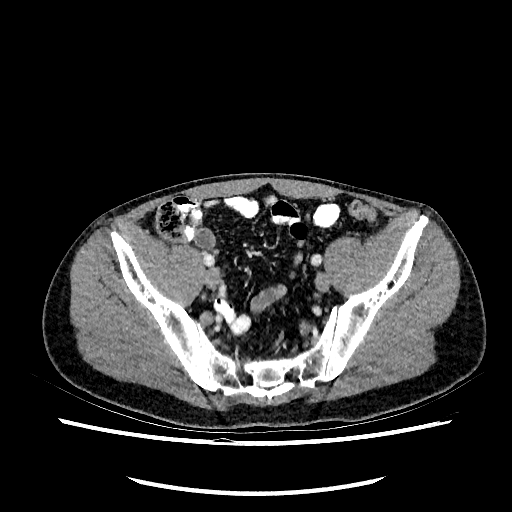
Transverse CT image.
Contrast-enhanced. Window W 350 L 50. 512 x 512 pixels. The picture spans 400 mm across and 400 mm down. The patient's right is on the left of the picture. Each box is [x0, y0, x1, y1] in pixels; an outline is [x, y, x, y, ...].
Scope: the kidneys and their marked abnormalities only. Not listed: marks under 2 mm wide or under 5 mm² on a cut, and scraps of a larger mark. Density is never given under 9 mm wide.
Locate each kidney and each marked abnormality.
No kidney is on this slice, which lies roughly 12 cm below the level of the kidneys.